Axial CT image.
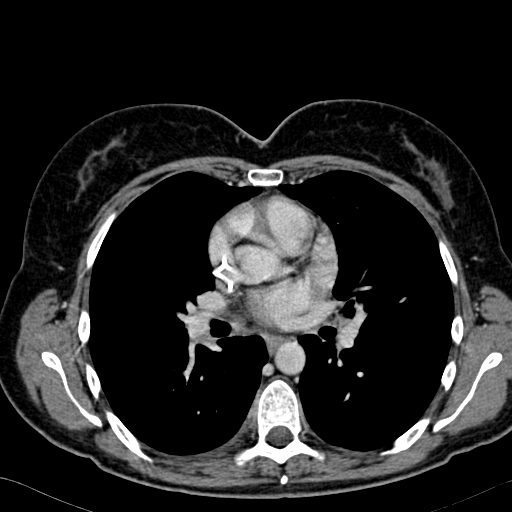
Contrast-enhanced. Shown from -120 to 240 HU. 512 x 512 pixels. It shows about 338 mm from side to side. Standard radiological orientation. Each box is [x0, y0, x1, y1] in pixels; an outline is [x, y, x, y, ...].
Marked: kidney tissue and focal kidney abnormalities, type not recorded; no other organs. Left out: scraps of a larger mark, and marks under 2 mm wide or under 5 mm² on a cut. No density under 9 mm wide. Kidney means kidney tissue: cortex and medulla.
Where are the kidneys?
The slice lies above the level of the kidneys, by roughly 11 cm; no kidney tissue is cut.
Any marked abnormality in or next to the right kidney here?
No.
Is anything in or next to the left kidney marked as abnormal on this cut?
No.